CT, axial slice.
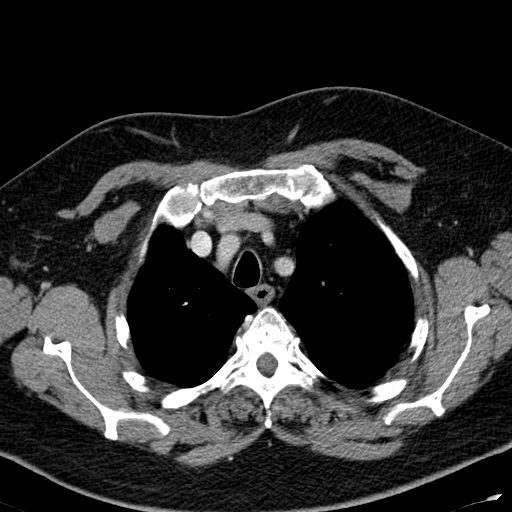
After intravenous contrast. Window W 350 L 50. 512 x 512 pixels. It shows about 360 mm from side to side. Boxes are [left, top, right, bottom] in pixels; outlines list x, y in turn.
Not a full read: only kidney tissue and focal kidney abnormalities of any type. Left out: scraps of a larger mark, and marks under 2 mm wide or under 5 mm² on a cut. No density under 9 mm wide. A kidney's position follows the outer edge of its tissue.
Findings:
This slice is roughly 22 cm above the level of the kidneys and shows no kidney.